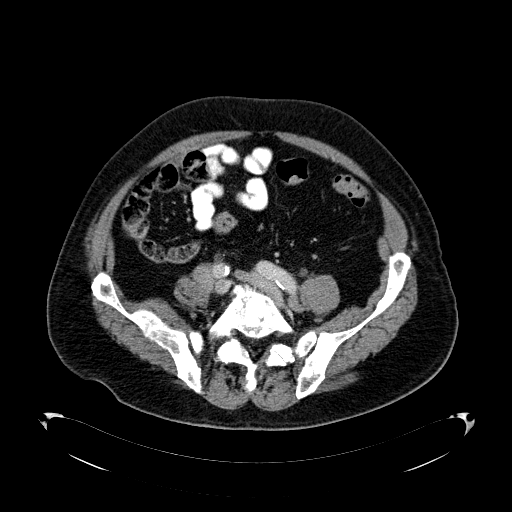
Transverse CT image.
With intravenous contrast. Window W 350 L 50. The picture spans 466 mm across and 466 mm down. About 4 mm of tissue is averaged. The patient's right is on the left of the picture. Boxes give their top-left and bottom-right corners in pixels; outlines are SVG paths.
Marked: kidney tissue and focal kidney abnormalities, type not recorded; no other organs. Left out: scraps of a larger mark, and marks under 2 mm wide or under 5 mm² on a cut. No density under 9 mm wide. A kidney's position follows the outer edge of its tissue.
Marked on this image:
The slice lies below the level of the kidneys, by about 9 cm; no kidney tissue is cut.